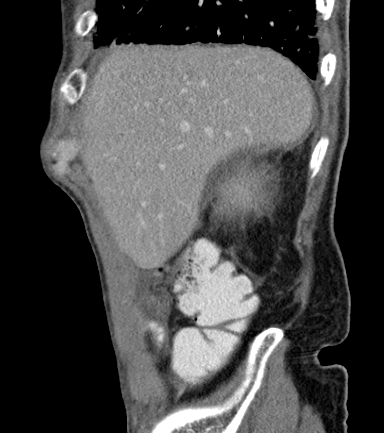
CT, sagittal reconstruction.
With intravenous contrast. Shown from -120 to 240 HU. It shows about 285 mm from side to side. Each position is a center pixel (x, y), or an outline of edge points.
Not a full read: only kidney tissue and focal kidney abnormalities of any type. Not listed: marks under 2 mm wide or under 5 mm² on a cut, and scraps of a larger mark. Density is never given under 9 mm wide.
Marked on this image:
Right kidney tissue: outline (243, 159) (249, 159) (252, 164) (263, 171) (266, 175) (266, 178) (272, 182) (267, 188) (268, 192) (274, 195) (272, 199) (272, 203) (270, 205) (251, 211) (236, 211) (232, 213) (222, 212) (219, 215) (216, 215) (214, 205) (218, 199) (216, 196) (216, 189) (218, 184) (227, 175) (231, 166) (235, 162).